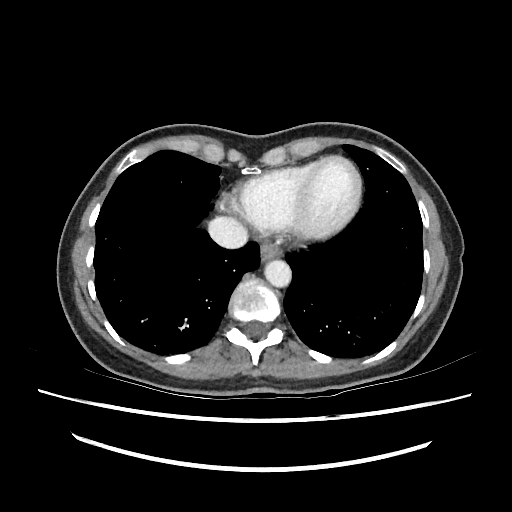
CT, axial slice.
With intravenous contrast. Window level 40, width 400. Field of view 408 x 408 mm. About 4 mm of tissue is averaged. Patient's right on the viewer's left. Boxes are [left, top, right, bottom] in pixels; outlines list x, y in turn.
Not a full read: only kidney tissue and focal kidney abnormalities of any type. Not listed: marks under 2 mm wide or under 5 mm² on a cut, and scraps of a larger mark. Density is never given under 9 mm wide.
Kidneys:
The slice lies above the level of the kidneys, by roughly 4 cm; no kidney tissue is cut.